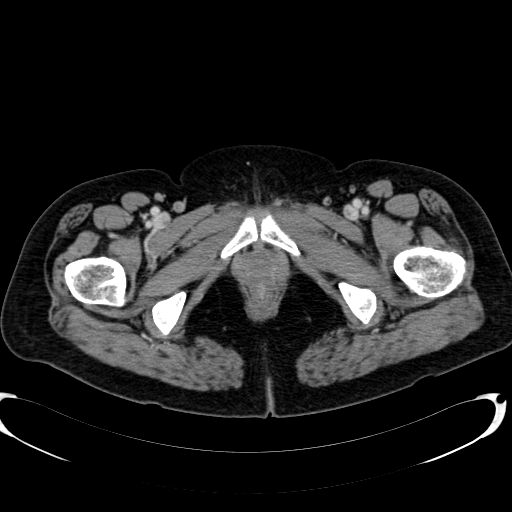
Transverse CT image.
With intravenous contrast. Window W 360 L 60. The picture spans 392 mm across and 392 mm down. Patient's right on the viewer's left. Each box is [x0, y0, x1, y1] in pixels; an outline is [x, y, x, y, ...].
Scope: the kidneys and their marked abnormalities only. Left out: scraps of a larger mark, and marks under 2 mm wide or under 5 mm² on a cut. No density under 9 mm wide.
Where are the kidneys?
This slice is about 20 cm below the level of the kidneys and shows no kidney.
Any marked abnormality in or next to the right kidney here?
No.
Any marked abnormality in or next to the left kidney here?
No.